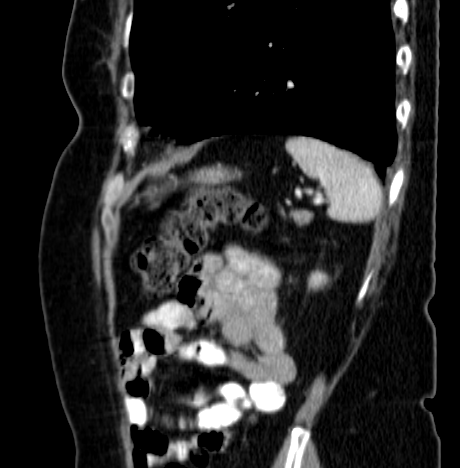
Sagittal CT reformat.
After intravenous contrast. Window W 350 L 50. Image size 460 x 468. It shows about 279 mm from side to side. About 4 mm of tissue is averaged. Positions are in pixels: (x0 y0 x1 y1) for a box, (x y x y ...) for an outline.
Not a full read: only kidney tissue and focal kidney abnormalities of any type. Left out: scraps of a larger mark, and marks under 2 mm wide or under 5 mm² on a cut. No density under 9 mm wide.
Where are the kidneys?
Left kidney (309 271 328 288).
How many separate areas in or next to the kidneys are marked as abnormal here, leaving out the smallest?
None to list on this cut.